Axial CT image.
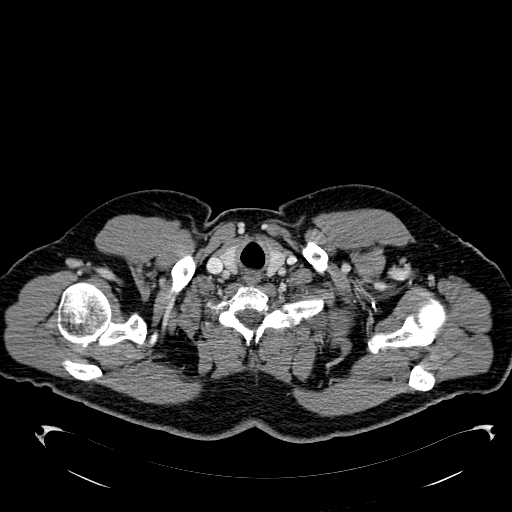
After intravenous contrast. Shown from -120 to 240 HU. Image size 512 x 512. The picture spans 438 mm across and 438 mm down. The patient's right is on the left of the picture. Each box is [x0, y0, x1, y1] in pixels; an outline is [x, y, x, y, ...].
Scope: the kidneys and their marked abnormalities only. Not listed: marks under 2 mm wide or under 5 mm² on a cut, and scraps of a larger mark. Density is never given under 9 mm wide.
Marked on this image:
The slice lies above the level of the kidneys, by roughly 28 cm; no kidney tissue is cut.